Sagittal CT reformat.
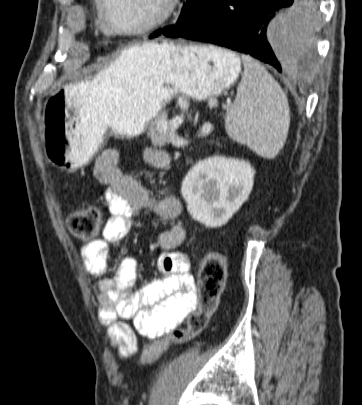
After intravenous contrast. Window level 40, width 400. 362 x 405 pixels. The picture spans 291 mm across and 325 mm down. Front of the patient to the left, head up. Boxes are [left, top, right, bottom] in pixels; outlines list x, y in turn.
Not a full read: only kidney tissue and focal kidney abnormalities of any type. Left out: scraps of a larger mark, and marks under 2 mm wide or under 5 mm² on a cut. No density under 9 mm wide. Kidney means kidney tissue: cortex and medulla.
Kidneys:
The left renal parenchyma is at [179, 153, 257, 230].
No focal abnormality is marked in the left kidney on this image.